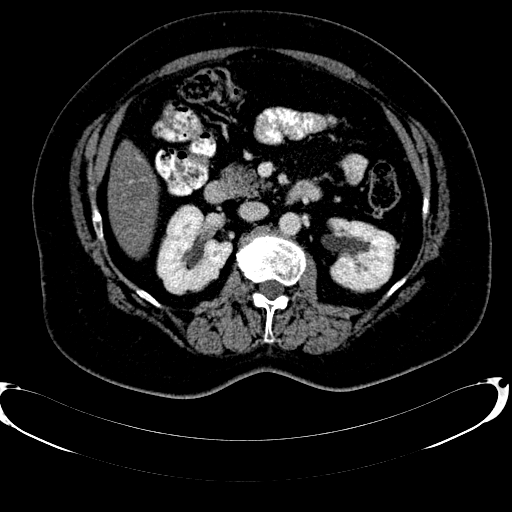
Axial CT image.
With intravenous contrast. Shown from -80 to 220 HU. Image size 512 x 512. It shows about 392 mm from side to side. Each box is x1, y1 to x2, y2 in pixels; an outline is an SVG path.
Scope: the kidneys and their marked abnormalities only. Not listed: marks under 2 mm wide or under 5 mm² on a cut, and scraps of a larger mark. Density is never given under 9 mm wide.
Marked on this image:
Right kidney tissue: x1=156 y1=204 x2=235 y2=296; the slice crosses its mid portion. Left kidney x1=328 y1=217 x2=397 y2=293.
No focal abnormality is marked in either kidney on this image.